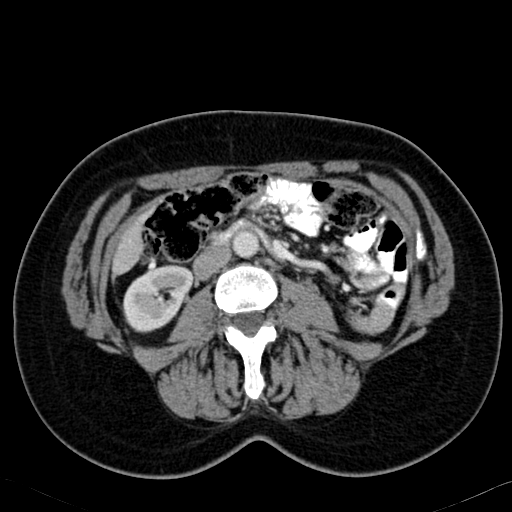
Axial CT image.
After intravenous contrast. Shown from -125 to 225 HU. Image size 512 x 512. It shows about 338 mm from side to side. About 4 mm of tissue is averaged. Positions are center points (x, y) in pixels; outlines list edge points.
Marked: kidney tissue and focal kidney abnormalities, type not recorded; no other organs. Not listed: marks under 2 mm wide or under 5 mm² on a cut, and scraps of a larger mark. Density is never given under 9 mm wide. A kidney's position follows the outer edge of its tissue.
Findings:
Right kidney tissue: outline (167, 265) (175, 265) (177, 267) (187, 269) (193, 276) (193, 284) (191, 286) (191, 289) (182, 300) (175, 314) (160, 329) (150, 333) (138, 332) (130, 325) (123, 312) (123, 300) (127, 289) (137, 278) (154, 269). No left kidney on this image.
No abnormality is recorded in the right kidney on this cut.